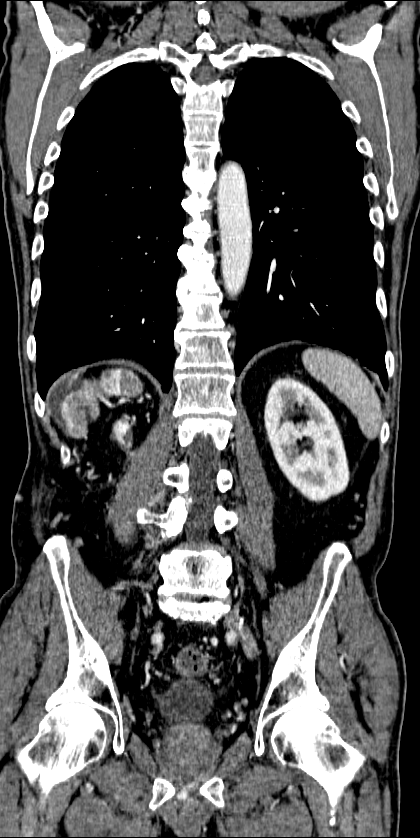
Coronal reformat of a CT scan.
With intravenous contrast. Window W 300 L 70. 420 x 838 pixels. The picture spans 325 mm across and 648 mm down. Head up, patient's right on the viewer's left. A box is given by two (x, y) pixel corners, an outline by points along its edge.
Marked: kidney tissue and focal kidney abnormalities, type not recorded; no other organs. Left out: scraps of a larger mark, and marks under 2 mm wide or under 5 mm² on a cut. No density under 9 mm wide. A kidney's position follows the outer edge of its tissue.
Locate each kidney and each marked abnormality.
The right renal fossa holds no kidney. Left kidney tissue: outline (286, 376) (294, 378) (299, 382) (302, 382) (306, 386) (311, 388) (321, 398) (321, 400) (325, 403) (327, 408) (333, 414) (334, 420) (338, 425) (340, 435) (342, 437) (346, 449) (349, 467) (349, 483) (345, 491) (329, 498) (325, 502) (313, 502) (309, 498) (304, 496) (290, 483) (283, 475) (274, 457) (272, 447) (269, 444) (264, 419) (265, 404) (267, 402) (269, 390) (273, 382) (277, 378) (284, 378).
The left kidney shows no marked lesion here.